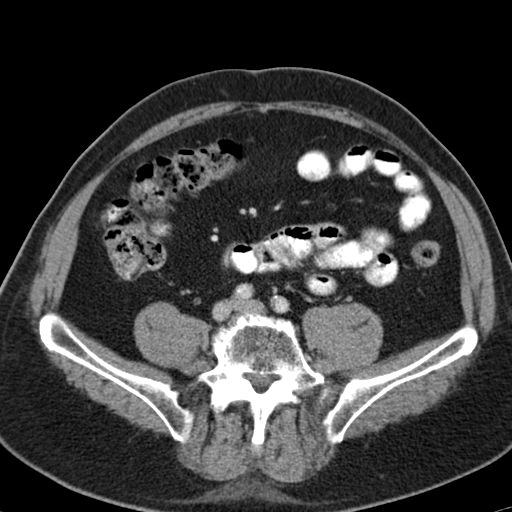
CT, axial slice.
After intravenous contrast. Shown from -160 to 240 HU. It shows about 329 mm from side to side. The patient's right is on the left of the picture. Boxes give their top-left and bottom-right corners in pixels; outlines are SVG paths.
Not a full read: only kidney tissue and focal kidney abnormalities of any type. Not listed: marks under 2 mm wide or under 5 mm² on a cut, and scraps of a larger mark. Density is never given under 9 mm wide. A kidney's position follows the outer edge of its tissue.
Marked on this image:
No kidney is on this slice, which lies about 3 cm below the level of the kidneys.